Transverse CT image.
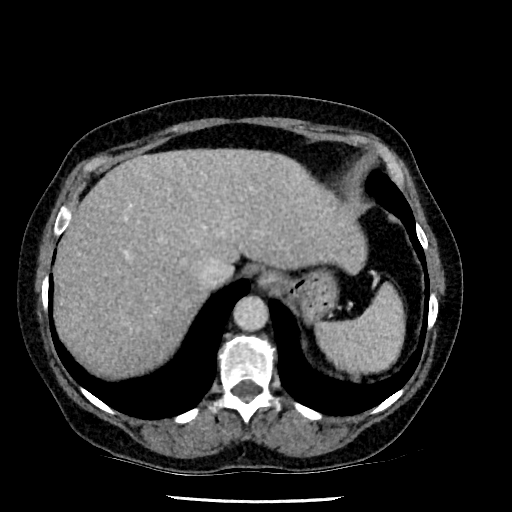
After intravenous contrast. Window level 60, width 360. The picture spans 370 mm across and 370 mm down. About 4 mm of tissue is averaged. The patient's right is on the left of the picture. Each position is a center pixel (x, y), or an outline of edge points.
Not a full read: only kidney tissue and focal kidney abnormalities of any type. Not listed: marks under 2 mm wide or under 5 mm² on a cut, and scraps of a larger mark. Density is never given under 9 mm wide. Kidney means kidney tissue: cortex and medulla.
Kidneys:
No kidney is on this slice, which lies about 3 cm above the level of the kidneys.